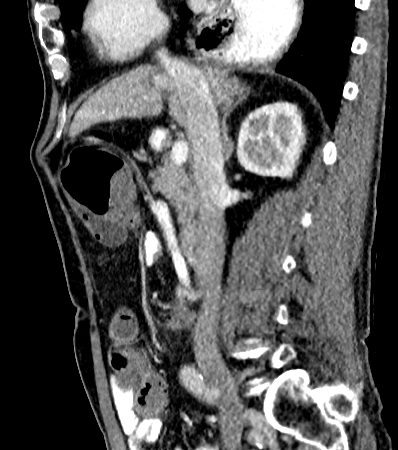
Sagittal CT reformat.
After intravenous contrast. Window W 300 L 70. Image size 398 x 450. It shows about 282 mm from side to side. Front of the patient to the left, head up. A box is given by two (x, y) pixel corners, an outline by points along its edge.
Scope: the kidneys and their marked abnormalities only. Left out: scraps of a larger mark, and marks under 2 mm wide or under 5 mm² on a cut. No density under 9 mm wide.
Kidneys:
Right kidney tissue: outline (278, 100) (288, 101) (296, 105) (302, 115) (306, 140) (299, 161) (297, 163) (296, 169) (290, 177) (261, 176) (254, 172) (247, 171) (241, 165) (237, 156) (238, 136) (242, 123) (249, 113) (255, 111) (264, 105) (268, 105).
The right kidney shows no marked abnormality here.